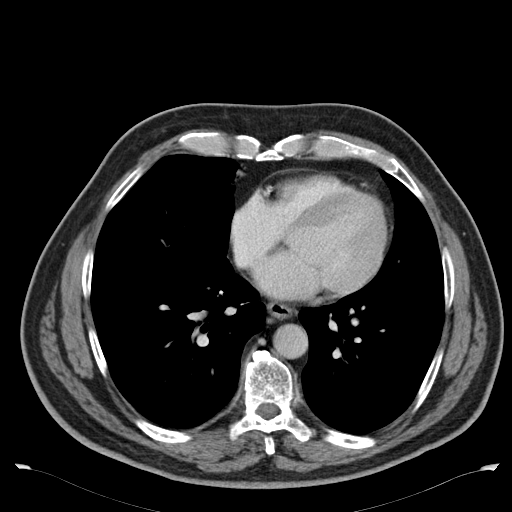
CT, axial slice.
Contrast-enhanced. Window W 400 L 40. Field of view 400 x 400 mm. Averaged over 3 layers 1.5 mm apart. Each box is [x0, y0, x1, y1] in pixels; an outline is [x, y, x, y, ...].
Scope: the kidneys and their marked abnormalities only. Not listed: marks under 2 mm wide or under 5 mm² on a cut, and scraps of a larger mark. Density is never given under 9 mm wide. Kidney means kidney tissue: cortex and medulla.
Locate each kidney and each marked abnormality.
This slice is about 9 cm above the level of the kidneys and shows no kidney.